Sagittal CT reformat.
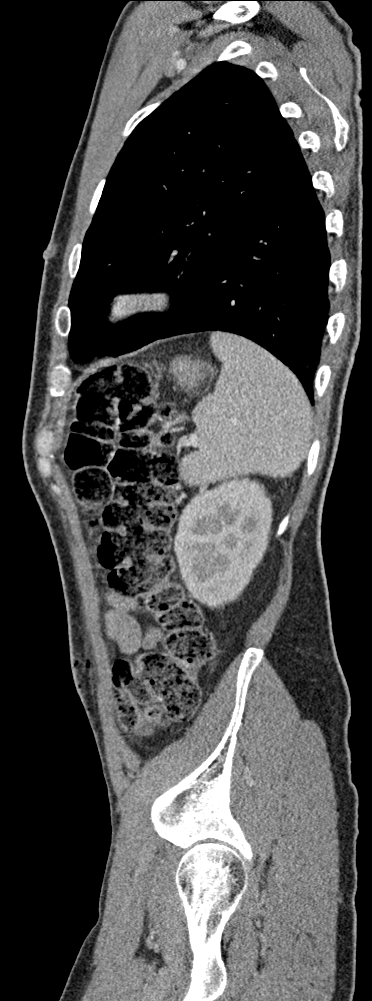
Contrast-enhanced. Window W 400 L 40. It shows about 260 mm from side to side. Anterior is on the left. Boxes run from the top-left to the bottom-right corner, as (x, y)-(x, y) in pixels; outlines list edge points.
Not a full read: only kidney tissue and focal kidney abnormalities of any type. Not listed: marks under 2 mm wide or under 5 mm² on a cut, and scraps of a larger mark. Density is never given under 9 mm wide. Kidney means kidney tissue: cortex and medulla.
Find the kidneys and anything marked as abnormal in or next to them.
Left kidney (171, 476)-(275, 612).
No lesion is recorded in the left kidney on this cut.